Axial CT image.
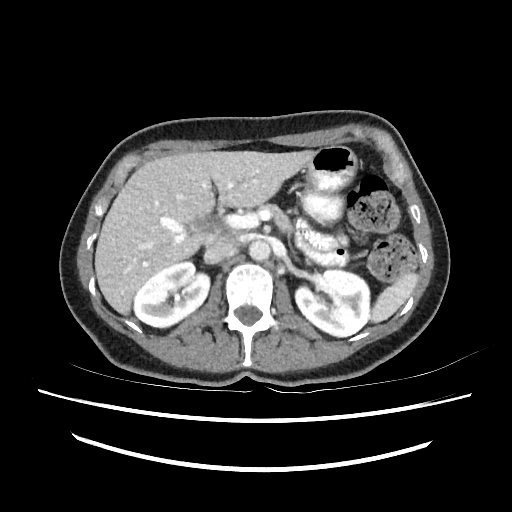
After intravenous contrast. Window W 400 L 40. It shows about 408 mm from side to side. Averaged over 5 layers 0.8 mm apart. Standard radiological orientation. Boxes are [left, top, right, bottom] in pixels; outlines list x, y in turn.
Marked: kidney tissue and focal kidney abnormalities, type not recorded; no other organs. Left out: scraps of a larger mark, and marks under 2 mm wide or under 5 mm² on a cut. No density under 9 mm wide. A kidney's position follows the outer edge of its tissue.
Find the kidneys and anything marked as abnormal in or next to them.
Right kidney [133, 261, 213, 329]. Left kidney tissue: [294, 267, 373, 340], cut through its mid portion.
No lesion is recorded in either kidney on this cut.